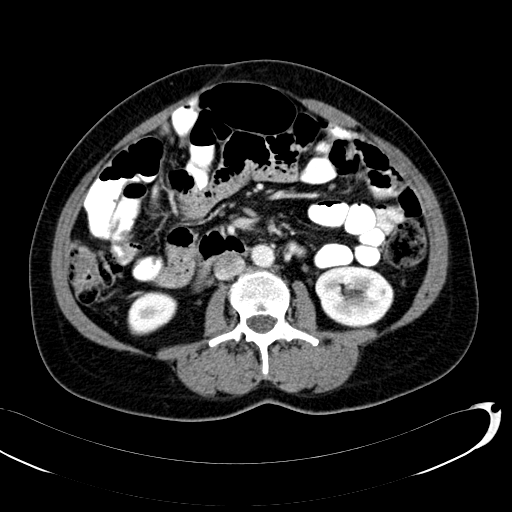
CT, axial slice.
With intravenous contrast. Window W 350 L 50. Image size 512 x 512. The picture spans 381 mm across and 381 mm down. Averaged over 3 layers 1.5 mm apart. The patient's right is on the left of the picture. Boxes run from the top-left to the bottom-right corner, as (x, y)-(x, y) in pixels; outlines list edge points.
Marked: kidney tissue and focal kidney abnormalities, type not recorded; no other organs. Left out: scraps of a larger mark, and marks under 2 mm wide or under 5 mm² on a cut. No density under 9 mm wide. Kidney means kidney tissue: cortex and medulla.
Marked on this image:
Right kidney tissue: outline (146, 294) (164, 294) (165, 296) (171, 297) (176, 302) (176, 312) (167, 324) (162, 325) (161, 327) (154, 329) (151, 332) (137, 333) (134, 332) (130, 327) (130, 309) (132, 308) (134, 302) (138, 298) (143, 297), at the level of its lower pole. Left kidney tissue: outline (339, 266) (357, 266) (361, 268) (374, 270) (382, 275) (384, 279) (390, 284) (392, 289) (392, 301) (390, 308) (383, 315) (383, 317) (380, 318) (376, 323) (368, 325) (367, 327) (351, 327) (350, 325) (341, 324) (338, 321) (333, 320) (322, 308) (320, 298) (318, 297) (315, 291) (315, 285) (318, 277) (331, 269) (339, 268).
No lesion is recorded in either kidney on this cut.